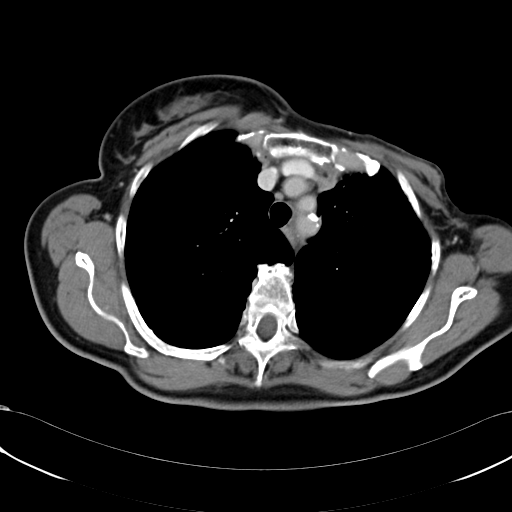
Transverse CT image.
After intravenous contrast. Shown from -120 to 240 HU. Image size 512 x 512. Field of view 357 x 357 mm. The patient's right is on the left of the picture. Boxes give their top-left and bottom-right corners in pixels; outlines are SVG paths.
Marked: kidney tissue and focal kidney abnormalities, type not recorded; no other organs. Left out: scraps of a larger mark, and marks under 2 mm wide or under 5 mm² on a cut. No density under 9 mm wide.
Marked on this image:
This slice is roughly 22 cm above the level of the kidneys and shows no kidney.